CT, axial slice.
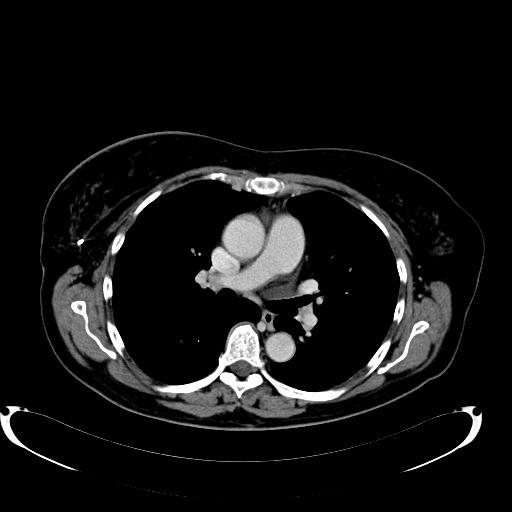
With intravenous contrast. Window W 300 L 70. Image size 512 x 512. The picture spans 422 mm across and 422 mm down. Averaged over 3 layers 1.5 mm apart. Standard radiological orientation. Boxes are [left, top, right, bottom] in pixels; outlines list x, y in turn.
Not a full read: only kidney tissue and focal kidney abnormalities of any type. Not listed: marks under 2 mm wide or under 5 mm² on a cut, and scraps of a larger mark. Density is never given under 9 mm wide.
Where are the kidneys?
This slice is roughly 13 cm above the level of the kidneys and shows no kidney.
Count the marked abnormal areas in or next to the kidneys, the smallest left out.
None.